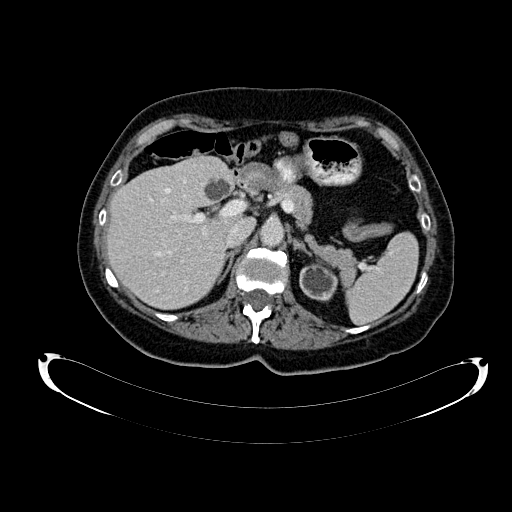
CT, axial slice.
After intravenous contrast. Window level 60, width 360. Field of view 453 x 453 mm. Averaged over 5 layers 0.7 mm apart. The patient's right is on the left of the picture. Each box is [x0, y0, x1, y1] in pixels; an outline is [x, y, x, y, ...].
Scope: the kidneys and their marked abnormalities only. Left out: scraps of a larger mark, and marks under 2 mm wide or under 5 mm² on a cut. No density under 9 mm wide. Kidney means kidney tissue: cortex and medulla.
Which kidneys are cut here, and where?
No right kidney on this image. Left kidney tissue: [297, 263, 340, 304], cut through its upper pole.
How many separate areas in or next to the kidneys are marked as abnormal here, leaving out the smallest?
None.
No abnormality is recorded in the left kidney on this cut.